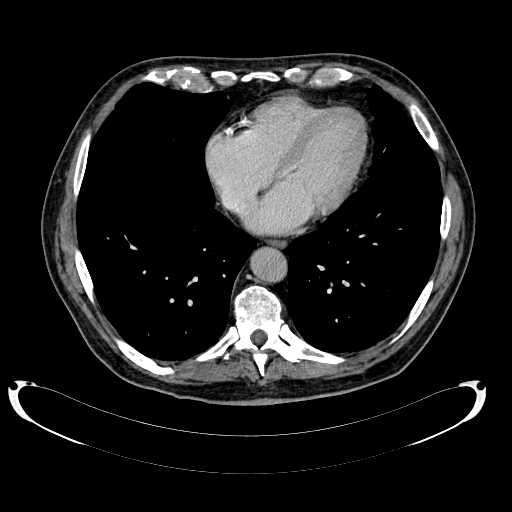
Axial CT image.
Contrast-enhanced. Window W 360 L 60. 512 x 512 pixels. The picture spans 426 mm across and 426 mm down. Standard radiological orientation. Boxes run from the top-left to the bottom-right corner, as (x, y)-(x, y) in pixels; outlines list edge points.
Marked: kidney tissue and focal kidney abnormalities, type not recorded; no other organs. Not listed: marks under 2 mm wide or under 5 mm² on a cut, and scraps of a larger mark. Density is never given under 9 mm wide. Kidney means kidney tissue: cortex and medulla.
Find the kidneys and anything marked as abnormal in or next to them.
The slice lies above the level of the kidneys, by roughly 7 cm; no kidney tissue is cut.